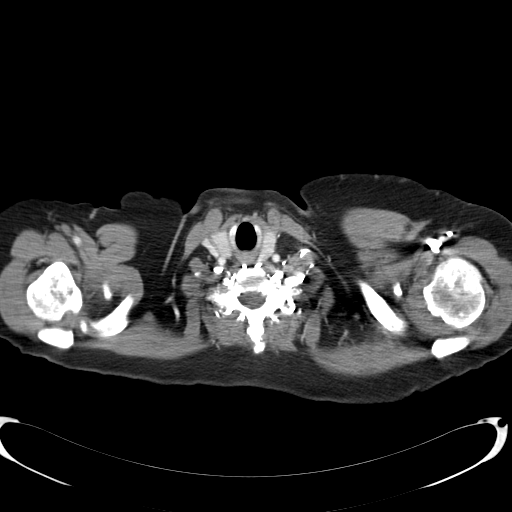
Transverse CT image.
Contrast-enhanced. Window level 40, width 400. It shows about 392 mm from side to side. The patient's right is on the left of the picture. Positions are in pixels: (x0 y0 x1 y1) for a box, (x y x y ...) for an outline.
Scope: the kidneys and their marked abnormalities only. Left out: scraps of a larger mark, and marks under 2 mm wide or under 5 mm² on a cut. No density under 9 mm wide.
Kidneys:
The slice lies above the level of the kidneys, by roughly 30 cm; no kidney tissue is cut.